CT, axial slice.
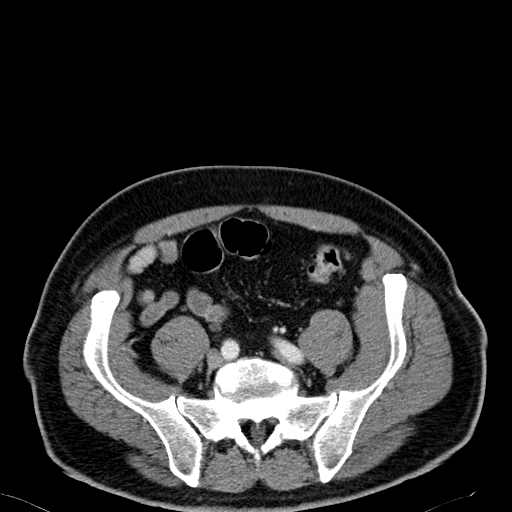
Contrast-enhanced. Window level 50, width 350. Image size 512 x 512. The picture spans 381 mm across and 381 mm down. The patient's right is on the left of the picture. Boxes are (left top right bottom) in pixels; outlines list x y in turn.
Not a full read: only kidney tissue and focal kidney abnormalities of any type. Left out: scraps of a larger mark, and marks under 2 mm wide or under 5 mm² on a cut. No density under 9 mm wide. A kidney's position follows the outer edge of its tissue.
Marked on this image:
The slice lies below the level of the kidneys, by roughly 9 cm; no kidney tissue is cut.